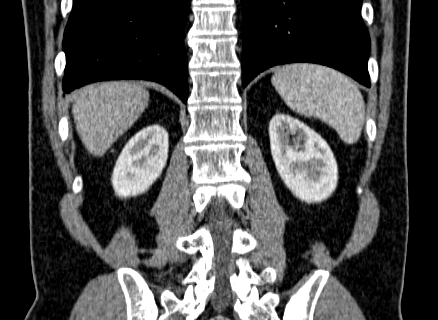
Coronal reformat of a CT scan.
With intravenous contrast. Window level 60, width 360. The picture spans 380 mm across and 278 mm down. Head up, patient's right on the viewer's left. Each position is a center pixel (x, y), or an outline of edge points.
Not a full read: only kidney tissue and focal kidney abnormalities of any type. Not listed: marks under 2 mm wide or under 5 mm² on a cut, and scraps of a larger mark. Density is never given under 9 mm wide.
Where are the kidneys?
Right kidney tissue: outline (150, 125) (160, 125) (165, 128) (168, 132) (169, 149) (167, 161) (161, 175) (150, 186) (149, 190) (141, 195) (135, 195) (130, 199) (121, 199) (117, 194) (113, 192) (112, 187) (112, 175) (114, 172) (115, 164) (122, 151) (121, 149) (125, 146) (128, 140) (138, 131). Left kidney tissue: outline (276, 114) (287, 114) (302, 121) (320, 135) (327, 142) (332, 150) (333, 155) (336, 159) (338, 180) (334, 192) (332, 192) (330, 197) (328, 197) (324, 201) (315, 202) (313, 204) (304, 202) (302, 199) (299, 199) (293, 195) (293, 193) (283, 182) (275, 166) (270, 150) (269, 125) (271, 119).
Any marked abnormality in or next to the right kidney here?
No. No lesion is recorded in the right kidney on this cut.
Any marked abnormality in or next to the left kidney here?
No. No focal abnormality is marked in the left kidney on this image.